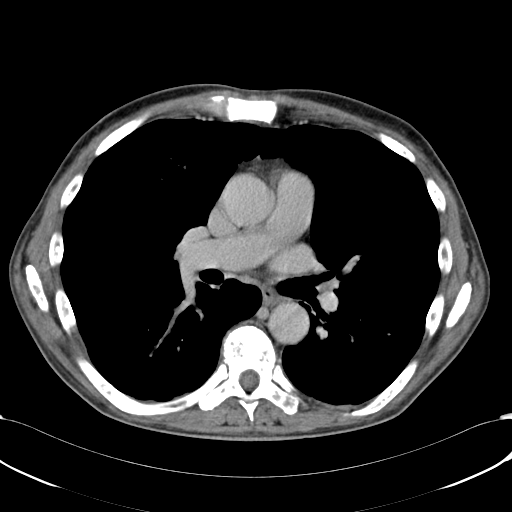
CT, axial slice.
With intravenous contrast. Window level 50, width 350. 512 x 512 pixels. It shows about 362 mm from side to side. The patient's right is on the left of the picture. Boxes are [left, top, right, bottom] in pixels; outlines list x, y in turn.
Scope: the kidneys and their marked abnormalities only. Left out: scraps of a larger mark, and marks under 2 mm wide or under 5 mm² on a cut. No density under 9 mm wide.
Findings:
The slice lies above the level of the kidneys, by about 14 cm; no kidney tissue is cut.